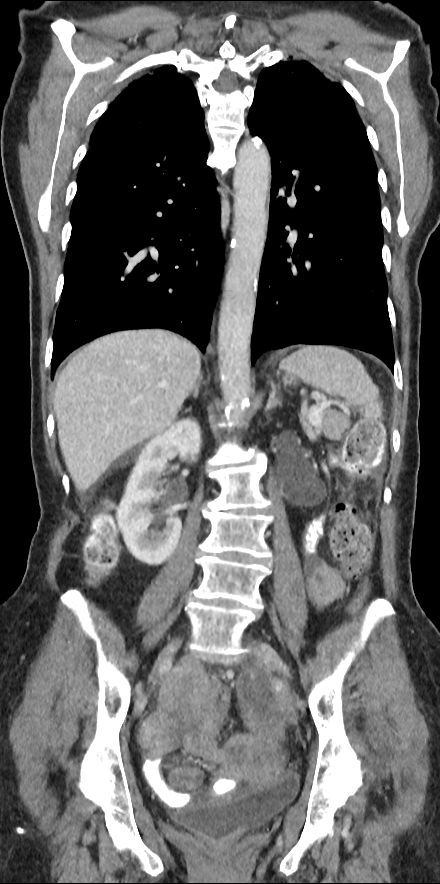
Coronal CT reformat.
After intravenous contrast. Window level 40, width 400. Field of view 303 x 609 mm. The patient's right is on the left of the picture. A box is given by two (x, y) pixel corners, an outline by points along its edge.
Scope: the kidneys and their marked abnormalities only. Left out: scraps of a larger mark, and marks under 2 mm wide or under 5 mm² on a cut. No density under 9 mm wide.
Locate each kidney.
Right kidney (115, 417)-(202, 567). No left kidney on this image.
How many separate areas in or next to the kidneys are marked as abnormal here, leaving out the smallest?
None.
No focal abnormality is marked in the right kidney on this image.